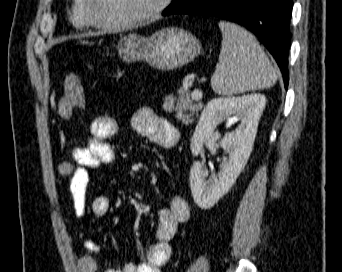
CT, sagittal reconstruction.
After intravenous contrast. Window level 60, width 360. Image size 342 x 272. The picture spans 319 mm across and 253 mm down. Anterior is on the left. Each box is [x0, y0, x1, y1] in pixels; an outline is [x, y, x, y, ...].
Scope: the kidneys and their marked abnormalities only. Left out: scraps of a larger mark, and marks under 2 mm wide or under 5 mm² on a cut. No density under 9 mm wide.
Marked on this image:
The left renal parenchyma is at [188, 91, 268, 211].
No abnormality is recorded in the left kidney on this cut.